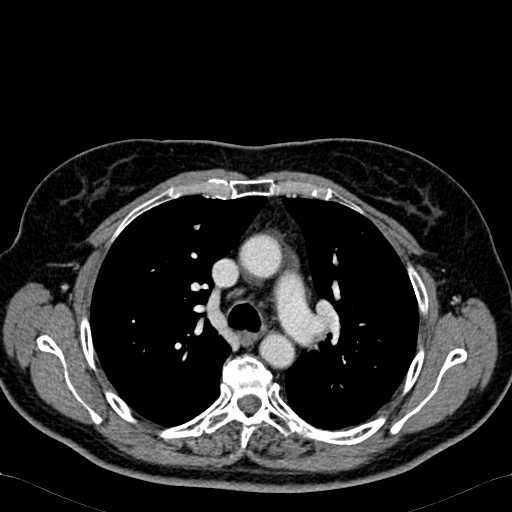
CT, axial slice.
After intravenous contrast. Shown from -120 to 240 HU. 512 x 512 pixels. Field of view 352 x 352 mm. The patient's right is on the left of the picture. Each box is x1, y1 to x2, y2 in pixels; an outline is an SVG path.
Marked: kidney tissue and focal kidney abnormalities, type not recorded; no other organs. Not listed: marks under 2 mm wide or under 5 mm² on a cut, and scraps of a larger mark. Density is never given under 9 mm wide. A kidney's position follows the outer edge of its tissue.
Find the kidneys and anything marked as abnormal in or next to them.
This slice is roughly 17 cm above the level of the kidney and shows no kidney.